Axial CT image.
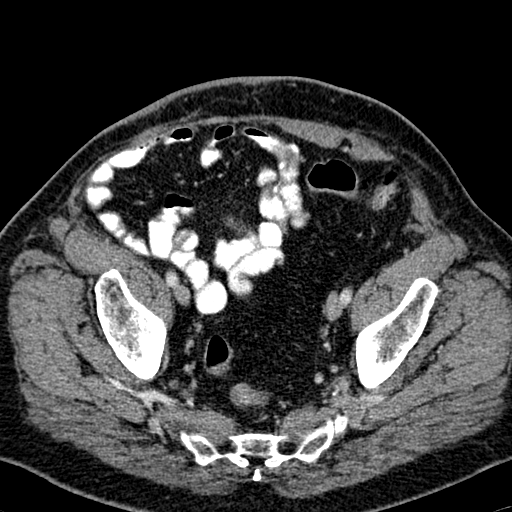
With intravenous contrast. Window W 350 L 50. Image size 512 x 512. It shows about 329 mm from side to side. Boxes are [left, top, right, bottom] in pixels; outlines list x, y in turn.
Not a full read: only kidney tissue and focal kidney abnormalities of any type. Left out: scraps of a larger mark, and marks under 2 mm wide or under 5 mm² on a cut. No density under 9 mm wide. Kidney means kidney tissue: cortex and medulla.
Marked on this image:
The slice lies below the level of the kidneys, by roughly 11 cm; no kidney tissue is cut.